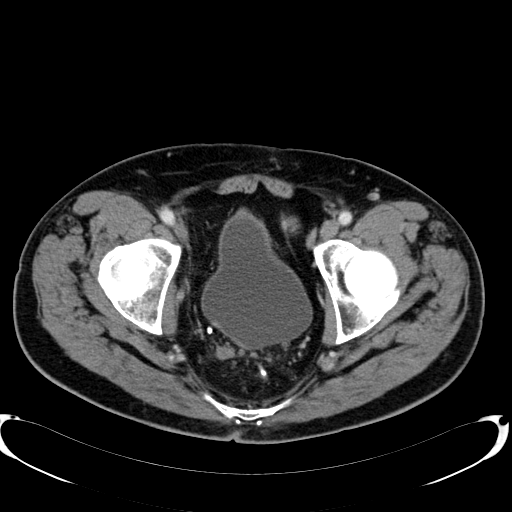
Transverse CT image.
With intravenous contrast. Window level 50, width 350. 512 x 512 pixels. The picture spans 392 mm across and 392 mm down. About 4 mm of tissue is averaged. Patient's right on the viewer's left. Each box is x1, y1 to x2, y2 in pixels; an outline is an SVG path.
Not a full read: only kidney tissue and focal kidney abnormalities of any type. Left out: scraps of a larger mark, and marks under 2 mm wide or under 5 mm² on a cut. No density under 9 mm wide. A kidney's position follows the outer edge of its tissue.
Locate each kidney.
This slice is roughly 13 cm below the level of the kidneys and shows no kidney.
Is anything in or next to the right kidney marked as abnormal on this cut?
No.
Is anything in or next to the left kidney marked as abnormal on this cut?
No.